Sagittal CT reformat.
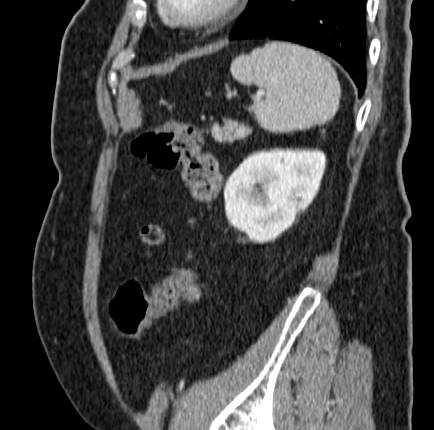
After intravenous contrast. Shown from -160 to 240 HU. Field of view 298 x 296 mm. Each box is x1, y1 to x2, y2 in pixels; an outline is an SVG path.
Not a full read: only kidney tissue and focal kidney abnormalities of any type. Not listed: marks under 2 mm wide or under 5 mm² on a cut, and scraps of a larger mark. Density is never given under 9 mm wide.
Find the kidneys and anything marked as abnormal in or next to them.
Left kidney tissue: outline M270 148H274L276 150H317L325 156V171L323 173L320 188L312 203L306 210L298 215L290 227L283 234L271 242H254L245 234L235 229L229 223L228 217L224 210L223 194L227 180L235 171L236 168L247 157L258 150H268Z.
Left renal focal abnormality, at x1=252 y1=189 x2=267 y2=203; only its edge is cut here.
Left renal focal abnormality, at x1=280 y1=157 x2=285 y2=164; smaller than 5 mm in this plane.